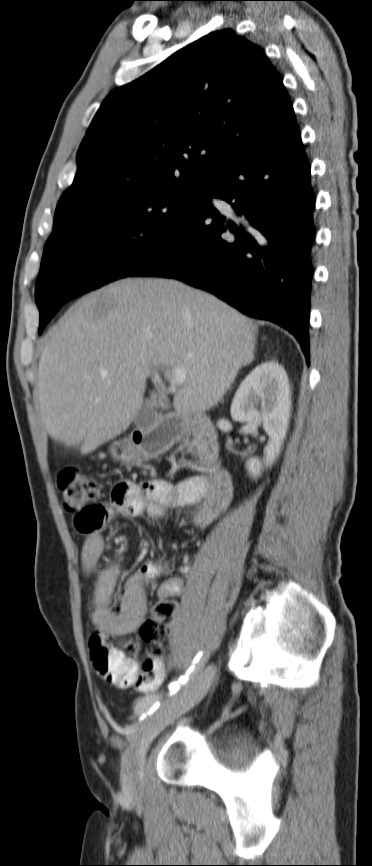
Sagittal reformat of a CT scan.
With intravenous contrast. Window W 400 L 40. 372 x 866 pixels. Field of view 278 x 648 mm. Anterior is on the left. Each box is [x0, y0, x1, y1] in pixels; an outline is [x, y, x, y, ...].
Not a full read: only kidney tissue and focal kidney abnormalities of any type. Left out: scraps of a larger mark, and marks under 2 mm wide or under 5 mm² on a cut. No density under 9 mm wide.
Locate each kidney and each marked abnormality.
The right renal parenchyma is at [229, 357, 293, 480].
No focal abnormality is marked in the right kidney on this image.